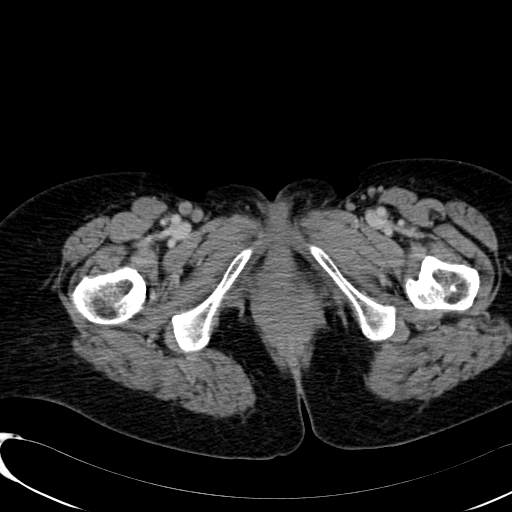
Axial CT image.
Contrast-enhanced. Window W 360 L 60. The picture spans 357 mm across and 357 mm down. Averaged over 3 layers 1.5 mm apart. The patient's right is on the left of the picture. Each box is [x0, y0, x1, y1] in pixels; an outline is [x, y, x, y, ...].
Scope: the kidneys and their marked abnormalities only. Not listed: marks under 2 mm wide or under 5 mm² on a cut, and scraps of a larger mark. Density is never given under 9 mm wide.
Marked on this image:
The slice lies below the level of the kidneys, by roughly 21 cm; no kidney tissue is cut.